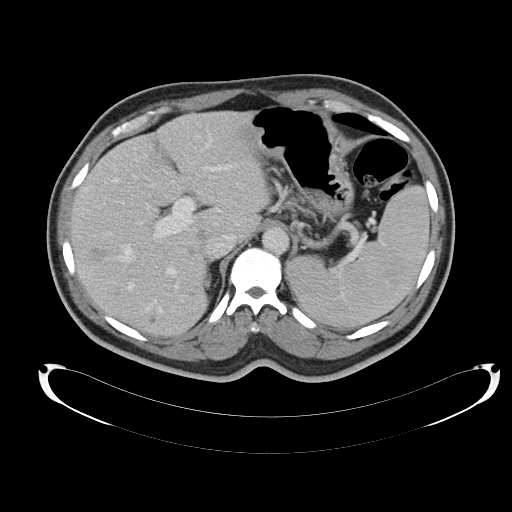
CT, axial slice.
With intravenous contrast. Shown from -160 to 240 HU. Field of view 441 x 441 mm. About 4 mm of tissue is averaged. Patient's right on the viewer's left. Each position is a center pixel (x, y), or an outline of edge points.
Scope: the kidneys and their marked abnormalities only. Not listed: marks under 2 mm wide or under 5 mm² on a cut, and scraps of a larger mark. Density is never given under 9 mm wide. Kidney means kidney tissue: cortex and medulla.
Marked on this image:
The slice lies above the level of the kidneys, by less than 3 cm; no kidney tissue is cut.